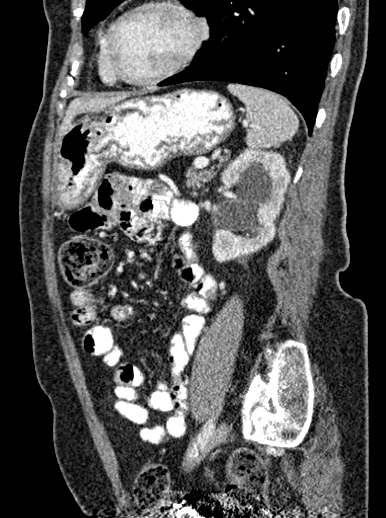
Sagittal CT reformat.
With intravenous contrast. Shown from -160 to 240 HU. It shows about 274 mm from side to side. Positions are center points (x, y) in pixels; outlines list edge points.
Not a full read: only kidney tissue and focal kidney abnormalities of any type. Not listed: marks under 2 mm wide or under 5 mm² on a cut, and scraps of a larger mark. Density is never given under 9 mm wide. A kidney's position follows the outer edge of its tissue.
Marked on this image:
Left kidney tissue: outline (252, 149) (258, 149) (260, 151) (274, 151) (277, 154) (281, 155) (285, 161) (286, 168) (290, 175) (290, 182) (286, 190) (285, 199) (282, 204) (281, 212) (275, 222) (275, 234) (271, 241) (258, 251) (250, 253) (244, 257) (241, 256) (239, 258) (228, 259) (226, 261) (219, 262) (216, 259) (213, 252) (213, 243) (216, 236) (216, 232) (219, 229) (226, 229) (233, 232) (236, 235) (250, 235) (257, 224) (259, 206) (264, 201) (266, 192) (271, 184) (269, 176) (260, 164) (250, 164) (245, 172) (241, 175) (242, 177) (239, 183) (234, 185) (223, 183) (223, 171) (227, 168) (228, 164) (245, 150).
No focal abnormality is recorded in the left kidney on this cut.